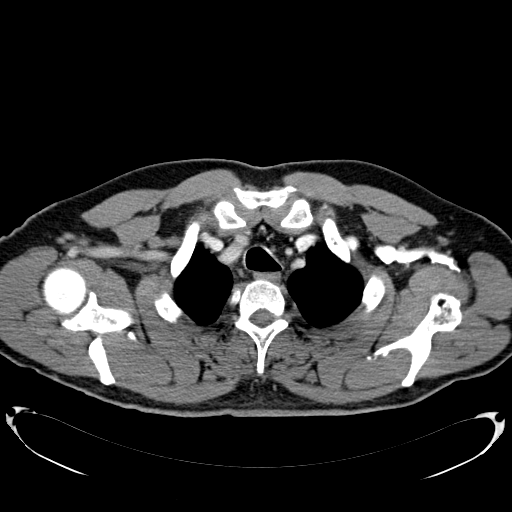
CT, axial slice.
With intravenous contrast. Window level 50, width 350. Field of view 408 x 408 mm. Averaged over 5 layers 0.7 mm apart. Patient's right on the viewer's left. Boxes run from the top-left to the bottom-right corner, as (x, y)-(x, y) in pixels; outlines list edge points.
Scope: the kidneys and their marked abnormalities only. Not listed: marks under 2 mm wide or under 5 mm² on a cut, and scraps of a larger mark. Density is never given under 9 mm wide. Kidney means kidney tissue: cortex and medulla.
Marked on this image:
The slice lies above the level of the kidneys, by about 28 cm; no kidney tissue is cut.